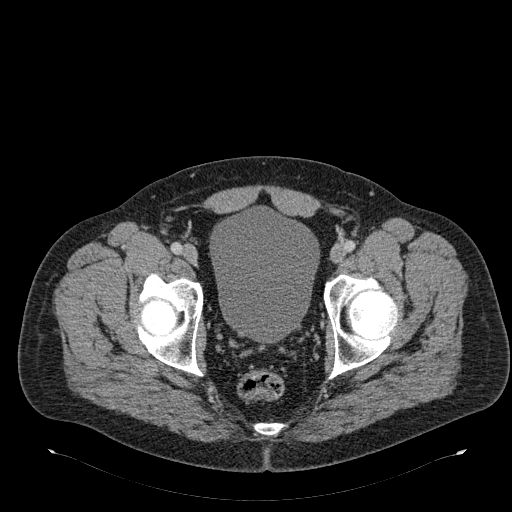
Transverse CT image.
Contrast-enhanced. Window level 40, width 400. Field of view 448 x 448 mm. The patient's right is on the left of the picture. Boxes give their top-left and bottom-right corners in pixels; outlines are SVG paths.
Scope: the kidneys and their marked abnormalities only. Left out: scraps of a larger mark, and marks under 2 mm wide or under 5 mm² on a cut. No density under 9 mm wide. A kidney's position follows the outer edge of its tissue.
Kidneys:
This slice is about 19 cm below the level of the kidneys and shows no kidney.